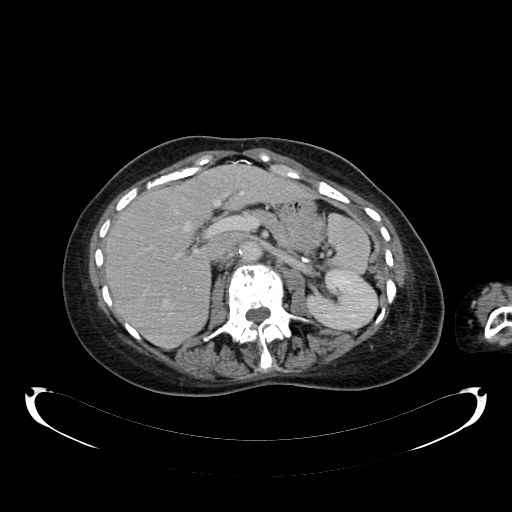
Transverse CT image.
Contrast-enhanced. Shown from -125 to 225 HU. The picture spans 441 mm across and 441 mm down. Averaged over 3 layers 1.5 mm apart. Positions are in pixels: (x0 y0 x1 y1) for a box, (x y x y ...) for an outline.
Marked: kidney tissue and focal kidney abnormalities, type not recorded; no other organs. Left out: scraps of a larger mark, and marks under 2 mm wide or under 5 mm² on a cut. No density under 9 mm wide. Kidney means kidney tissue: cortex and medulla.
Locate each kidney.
No right kidney on this image. Left kidney tissue: (305 268 380 332), cut through its middle third.
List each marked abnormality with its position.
No abnormality is recorded in the left kidney on this cut.